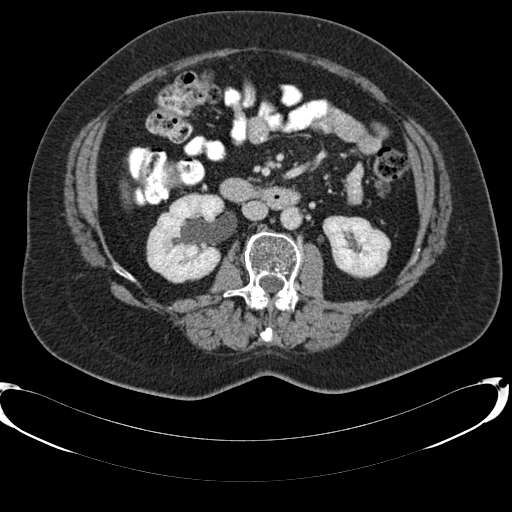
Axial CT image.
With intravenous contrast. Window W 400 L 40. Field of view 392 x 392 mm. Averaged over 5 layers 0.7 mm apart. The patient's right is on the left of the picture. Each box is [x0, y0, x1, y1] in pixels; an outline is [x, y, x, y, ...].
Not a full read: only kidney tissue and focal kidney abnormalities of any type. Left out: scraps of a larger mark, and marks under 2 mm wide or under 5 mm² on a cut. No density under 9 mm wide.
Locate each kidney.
Right kidney tissue: outline [206, 195, 213, 195, 220, 198, 222, 201, 223, 200, 223, 208, 215, 217, 215, 220, 208, 221, 201, 215, 191, 216, 185, 220, 181, 225, 179, 233, 173, 239, 173, 243, 175, 246, 185, 246, 188, 248, 215, 247, 216, 249, 214, 250, 218, 251, 220, 260, 218, 261, 215, 267, 206, 275, 201, 276, 197, 279, 177, 283, 168, 279, 159, 271, 150, 268, 147, 262, 147, 241, 151, 230, 157, 225, 157, 221, 159, 218, 171, 207, 173, 203, 187, 196], cut through its mid portion. Left kidney tissue: outline [329, 217, 363, 218, 372, 226, 373, 229, 385, 234, 389, 238, 390, 250, 387, 255, 387, 263, 383, 269, 374, 275, 362, 277, 346, 273, 340, 268, 333, 257, 333, 249, 326, 232, 324, 232, 323, 230, 323, 224, 325, 223, 323, 221, 325, 221], cut through its lower pole.
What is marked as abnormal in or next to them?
No lesion is recorded in either kidney on this cut.